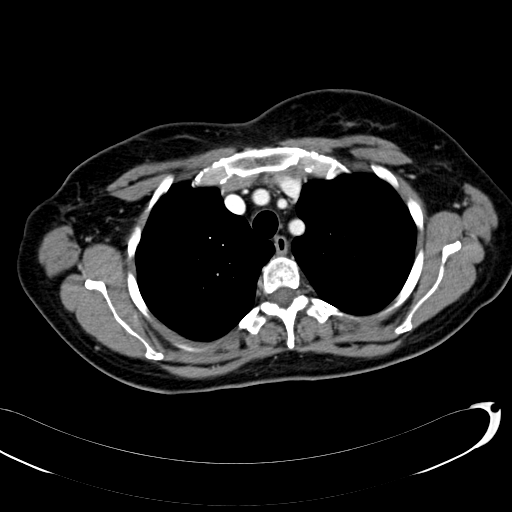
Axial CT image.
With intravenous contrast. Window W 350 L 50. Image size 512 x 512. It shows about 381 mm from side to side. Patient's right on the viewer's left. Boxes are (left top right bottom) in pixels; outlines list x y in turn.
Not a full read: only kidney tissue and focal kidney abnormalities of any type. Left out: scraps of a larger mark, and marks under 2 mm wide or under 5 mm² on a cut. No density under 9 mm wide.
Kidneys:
No kidney is on this slice, which lies roughly 22 cm above the level of the kidneys.